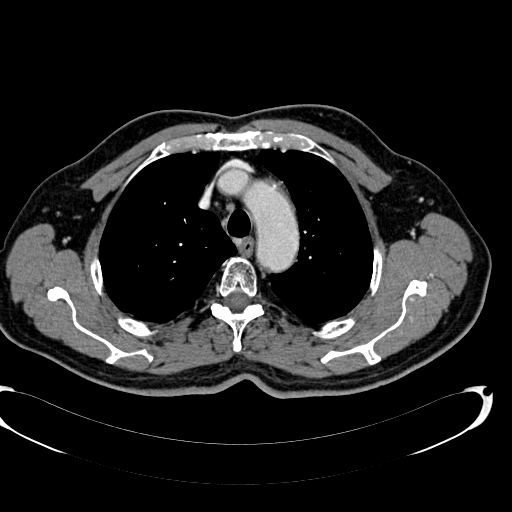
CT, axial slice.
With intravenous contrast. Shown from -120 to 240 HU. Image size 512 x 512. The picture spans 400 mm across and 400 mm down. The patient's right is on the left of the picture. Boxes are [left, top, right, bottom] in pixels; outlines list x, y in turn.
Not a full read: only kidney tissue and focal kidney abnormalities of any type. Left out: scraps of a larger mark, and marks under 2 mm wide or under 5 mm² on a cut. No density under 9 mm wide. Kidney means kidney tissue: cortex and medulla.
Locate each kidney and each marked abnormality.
This slice is roughly 23 cm above the level of the kidney and shows no kidney.